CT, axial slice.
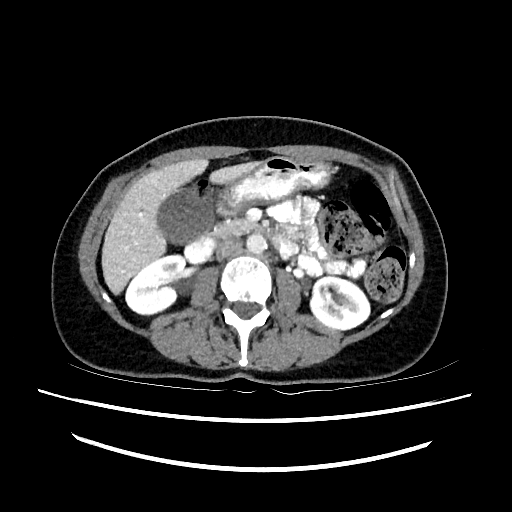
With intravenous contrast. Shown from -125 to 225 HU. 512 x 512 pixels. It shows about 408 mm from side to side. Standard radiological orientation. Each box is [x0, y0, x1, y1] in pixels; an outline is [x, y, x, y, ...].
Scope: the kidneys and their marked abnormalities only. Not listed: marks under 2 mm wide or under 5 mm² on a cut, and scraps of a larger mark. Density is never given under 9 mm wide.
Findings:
The right renal parenchyma is at [123, 253, 188, 317]. The left renal parenchyma is at [308, 274, 373, 332].
No focal abnormality is marked in either kidney on this image.